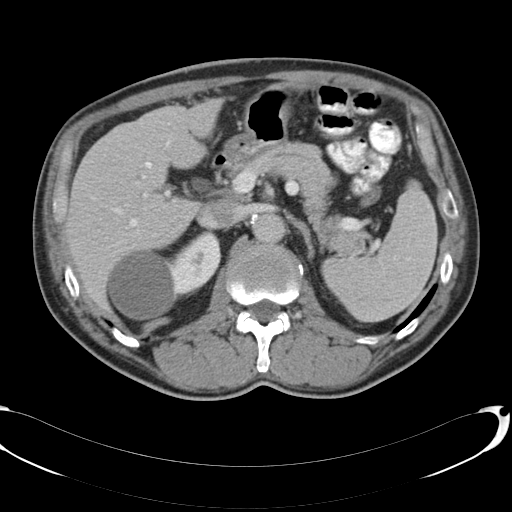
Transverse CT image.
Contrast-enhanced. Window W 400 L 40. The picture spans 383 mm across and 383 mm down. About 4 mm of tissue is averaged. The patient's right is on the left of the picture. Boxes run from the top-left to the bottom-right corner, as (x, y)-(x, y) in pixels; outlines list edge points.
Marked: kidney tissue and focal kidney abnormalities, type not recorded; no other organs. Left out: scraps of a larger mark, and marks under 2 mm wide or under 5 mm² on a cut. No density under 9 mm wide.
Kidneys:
Right kidney tissue: outline (205, 234) (213, 234) (218, 242) (219, 253) (221, 254) (221, 258) (219, 259) (219, 265) (217, 270) (211, 276) (209, 281) (195, 288) (197, 289) (189, 291) (182, 297) (177, 298) (173, 291) (173, 282) (169, 271) (169, 265) (172, 262) (178, 260) (180, 253) (188, 245) (190, 245) (195, 239) (197, 239) (201, 235), cut through its upper third. No left kidney on this image.
| Finding | Site and notes | Size | Density | Location |
|---|---|---|---|---|
| focal lesion, right kidney | lateral part | 54 mm | about 30 HU inside, lower than the kidney tissue beside it (about 140 HU) | outline (151, 249) (157, 255) (168, 261) (169, 270) (173, 281) (173, 290) (177, 298) (168, 310) (158, 316) (151, 318) (131, 318) (121, 312) (115, 306) (111, 297) (107, 293) (106, 283) (111, 271) (123, 257) (134, 251) |